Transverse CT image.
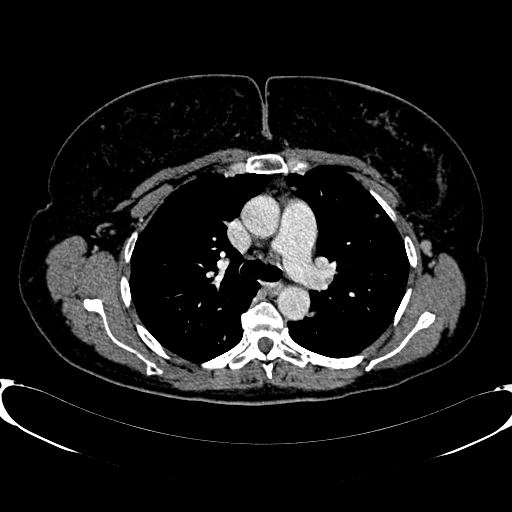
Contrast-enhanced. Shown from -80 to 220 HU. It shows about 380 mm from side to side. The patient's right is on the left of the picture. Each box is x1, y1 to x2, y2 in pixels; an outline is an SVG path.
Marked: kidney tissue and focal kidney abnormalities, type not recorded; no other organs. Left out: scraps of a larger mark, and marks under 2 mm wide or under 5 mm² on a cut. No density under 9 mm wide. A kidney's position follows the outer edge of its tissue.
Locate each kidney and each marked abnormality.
This slice is about 13 cm above the level of the kidneys and shows no kidney.